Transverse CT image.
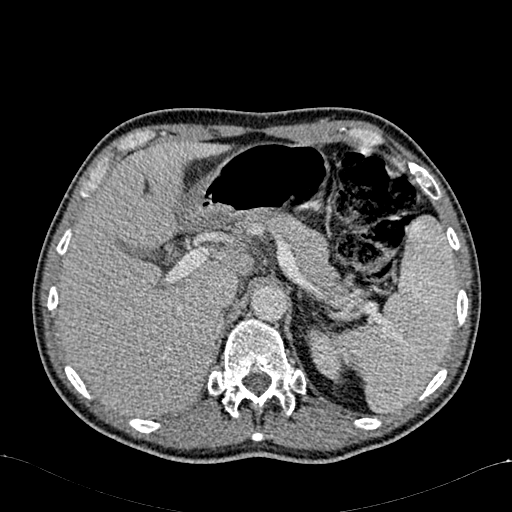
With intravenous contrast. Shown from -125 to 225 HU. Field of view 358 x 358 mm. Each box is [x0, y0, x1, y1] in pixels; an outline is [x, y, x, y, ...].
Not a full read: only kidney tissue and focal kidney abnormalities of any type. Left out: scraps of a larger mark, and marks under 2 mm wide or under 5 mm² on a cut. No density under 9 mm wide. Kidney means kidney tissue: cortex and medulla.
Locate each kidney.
No right kidney on this image. Left kidney tissue: [304, 326, 344, 382], at the level of its upper pole.
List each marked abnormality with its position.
The left kidney shows no marked focal lesion here.